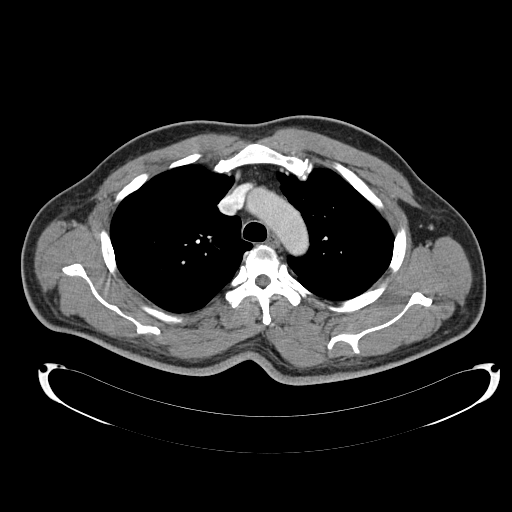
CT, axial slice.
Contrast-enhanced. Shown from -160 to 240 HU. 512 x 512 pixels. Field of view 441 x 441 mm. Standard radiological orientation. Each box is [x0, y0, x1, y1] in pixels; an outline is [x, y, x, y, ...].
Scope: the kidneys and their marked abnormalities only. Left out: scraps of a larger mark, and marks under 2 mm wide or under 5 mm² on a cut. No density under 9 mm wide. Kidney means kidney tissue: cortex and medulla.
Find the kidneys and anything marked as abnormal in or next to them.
No kidney is on this slice, which lies about 18 cm above the level of the kidneys.